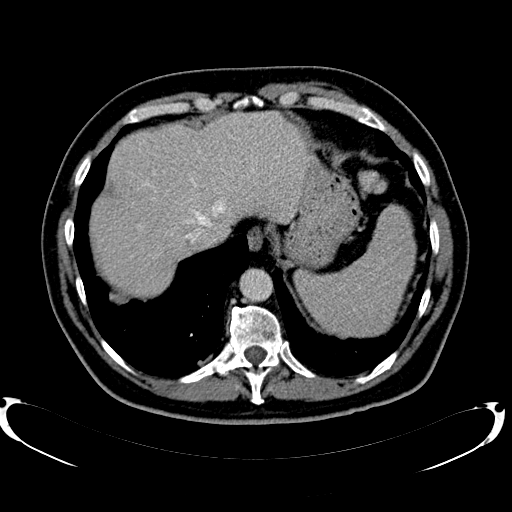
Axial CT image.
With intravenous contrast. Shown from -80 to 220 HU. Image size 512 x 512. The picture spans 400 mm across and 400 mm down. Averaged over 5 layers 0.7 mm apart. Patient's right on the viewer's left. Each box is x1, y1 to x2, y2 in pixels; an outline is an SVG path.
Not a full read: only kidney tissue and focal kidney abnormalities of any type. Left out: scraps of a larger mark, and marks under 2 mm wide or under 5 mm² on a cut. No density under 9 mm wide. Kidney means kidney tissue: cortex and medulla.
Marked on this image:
The slice lies above the level of the kidneys, by about 3 cm; no kidney tissue is cut.